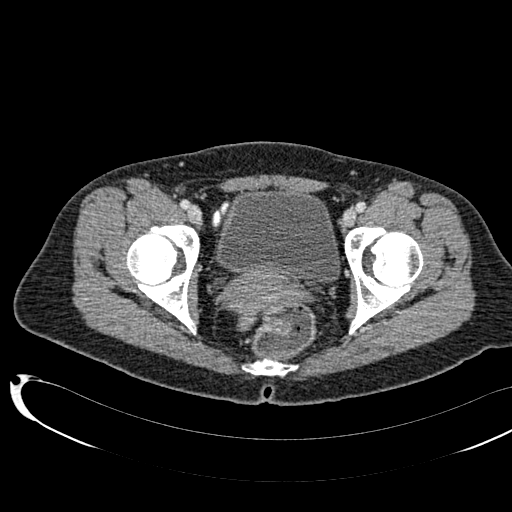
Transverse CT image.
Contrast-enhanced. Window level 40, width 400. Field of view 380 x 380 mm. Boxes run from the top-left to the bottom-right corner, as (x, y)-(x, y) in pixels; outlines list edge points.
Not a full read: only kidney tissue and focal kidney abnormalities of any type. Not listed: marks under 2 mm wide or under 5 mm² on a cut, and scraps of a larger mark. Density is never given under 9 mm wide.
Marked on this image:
The slice lies below the level of the kidneys, by about 15 cm; no kidney tissue is cut.